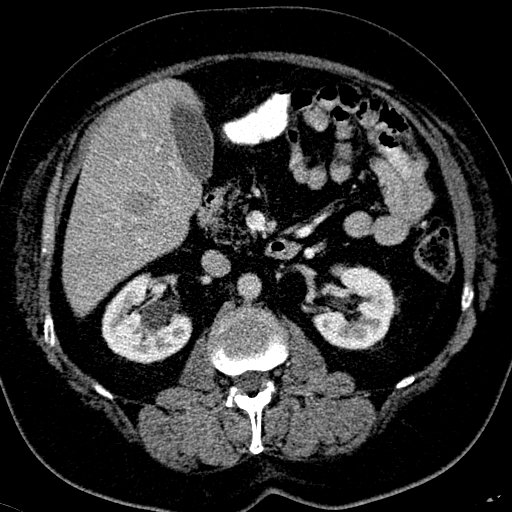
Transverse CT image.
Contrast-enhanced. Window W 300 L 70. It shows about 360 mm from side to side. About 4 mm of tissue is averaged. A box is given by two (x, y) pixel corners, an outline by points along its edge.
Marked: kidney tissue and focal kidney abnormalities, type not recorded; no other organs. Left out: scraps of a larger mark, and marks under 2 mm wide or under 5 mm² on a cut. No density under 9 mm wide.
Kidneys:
The right renal parenchyma is at (100, 272)-(194, 365), cut through its interpolar region. Left kidney tissue: (312, 264)-(397, 350), cut through its interpolar region.
No focal abnormality is marked in either kidney on this image.